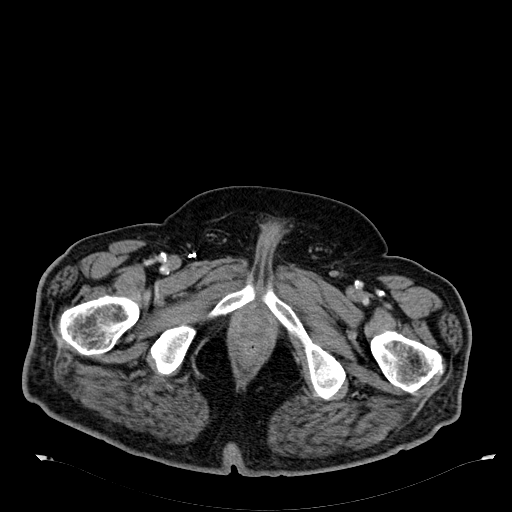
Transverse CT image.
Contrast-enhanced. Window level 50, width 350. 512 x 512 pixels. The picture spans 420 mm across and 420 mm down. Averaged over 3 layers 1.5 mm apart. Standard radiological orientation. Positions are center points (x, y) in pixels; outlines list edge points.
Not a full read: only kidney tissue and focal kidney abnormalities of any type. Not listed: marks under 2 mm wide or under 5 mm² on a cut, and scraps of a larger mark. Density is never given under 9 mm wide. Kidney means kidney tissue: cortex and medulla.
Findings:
No kidney is on this slice, which lies about 24 cm below the level of the kidneys.